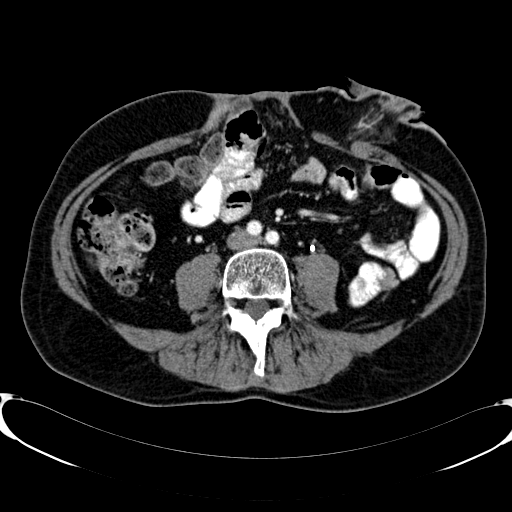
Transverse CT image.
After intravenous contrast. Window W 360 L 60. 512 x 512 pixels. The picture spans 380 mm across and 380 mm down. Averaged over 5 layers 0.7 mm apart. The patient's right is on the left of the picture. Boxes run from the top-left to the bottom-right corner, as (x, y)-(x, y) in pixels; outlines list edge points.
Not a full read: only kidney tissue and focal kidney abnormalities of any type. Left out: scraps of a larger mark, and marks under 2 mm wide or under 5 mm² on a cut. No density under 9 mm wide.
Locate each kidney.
This slice is about 3 cm below the level of the kidneys and shows no kidney.
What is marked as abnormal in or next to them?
None.